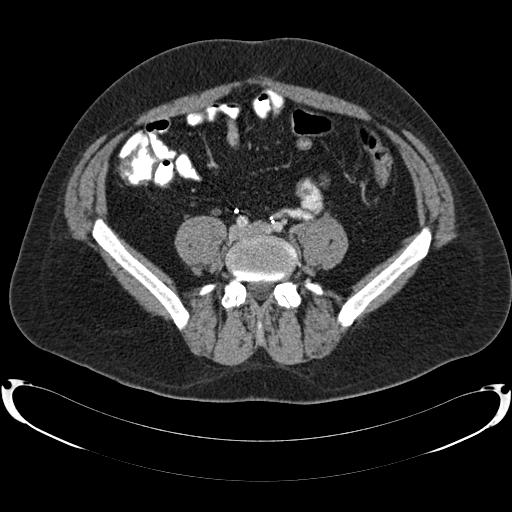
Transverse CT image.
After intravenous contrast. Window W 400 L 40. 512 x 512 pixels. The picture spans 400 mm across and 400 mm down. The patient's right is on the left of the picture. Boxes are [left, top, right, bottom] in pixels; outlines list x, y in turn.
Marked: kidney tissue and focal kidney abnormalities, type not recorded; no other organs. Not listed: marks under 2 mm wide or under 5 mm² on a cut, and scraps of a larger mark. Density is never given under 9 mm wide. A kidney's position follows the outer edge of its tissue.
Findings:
This slice is roughly 5 cm below the level of the kidneys and shows no kidney.